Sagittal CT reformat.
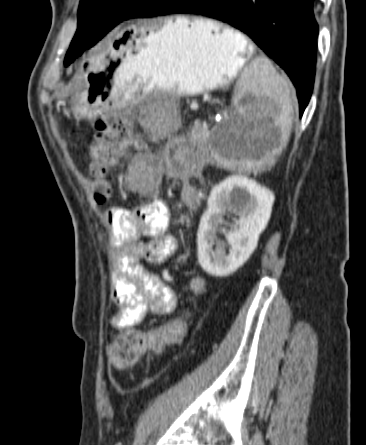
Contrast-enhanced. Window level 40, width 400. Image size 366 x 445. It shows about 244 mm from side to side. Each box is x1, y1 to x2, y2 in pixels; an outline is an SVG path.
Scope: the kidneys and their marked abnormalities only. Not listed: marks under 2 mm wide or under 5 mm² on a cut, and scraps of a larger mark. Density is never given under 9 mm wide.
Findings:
Left kidney x1=194 y1=175 x2=276 y2=280.
The left kidney has an abnormality of 1.5 x 1.5 cm, at x1=228 y1=183 x2=252 y2=208; attenuation near 20 HU, near water density.